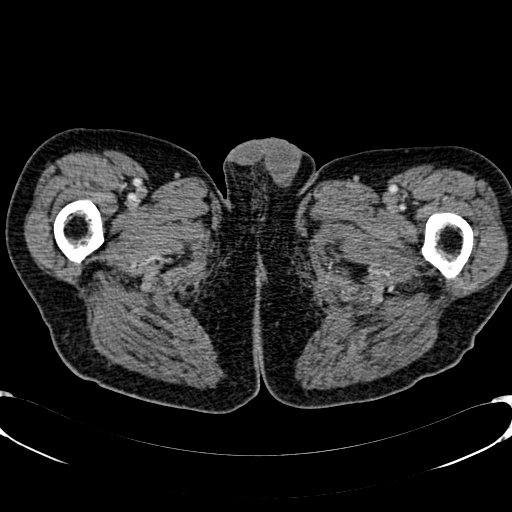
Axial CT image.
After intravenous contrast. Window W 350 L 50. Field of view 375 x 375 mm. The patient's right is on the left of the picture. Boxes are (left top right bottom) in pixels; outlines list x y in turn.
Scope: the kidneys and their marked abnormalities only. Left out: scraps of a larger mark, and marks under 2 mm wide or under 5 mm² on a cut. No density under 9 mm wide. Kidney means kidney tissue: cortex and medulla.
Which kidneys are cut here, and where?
The slice lies below the level of the kidneys, by about 25 cm; no kidney tissue is cut.
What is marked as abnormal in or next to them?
None.